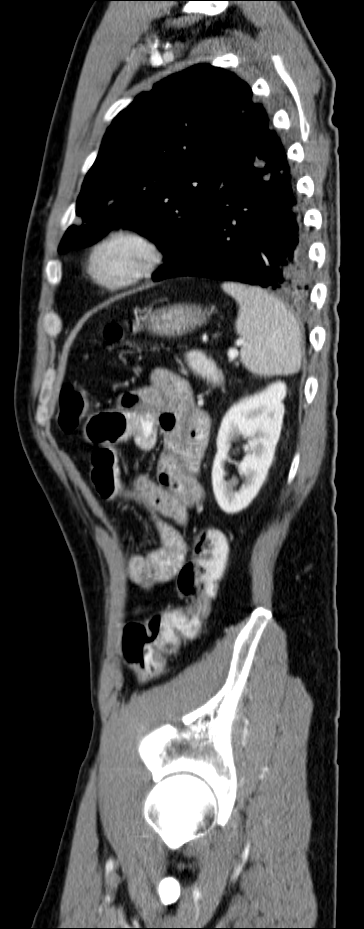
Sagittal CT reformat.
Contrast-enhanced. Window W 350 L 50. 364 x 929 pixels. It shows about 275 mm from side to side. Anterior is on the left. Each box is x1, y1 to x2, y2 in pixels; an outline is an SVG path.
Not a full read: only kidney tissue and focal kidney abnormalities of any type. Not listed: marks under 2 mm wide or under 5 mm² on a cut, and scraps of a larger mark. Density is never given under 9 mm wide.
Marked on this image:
The left renal parenchyma is at x1=210 y1=380 x2=288 y2=516.